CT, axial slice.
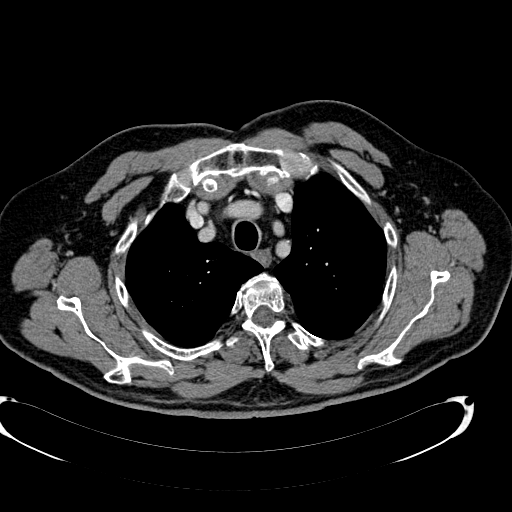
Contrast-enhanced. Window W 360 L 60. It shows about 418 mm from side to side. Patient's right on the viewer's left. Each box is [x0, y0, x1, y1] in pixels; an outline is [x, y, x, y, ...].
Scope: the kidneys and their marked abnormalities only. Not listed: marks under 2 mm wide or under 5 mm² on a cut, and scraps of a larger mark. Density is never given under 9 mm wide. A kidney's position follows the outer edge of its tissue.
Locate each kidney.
The slice lies above the level of the kidneys, by roughly 23 cm; no kidney tissue is cut.
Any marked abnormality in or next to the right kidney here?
No.
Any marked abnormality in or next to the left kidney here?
No.